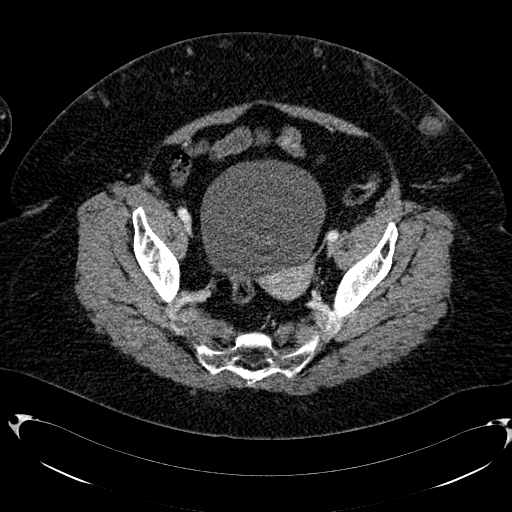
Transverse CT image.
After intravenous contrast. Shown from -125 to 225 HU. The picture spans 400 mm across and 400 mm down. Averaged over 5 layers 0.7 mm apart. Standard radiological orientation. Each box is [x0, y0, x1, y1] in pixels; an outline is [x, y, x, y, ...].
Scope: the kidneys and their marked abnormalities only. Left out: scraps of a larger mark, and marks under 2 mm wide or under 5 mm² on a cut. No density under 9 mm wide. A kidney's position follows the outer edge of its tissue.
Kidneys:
The slice lies below the level of the kidneys, by about 9 cm; no kidney tissue is cut.